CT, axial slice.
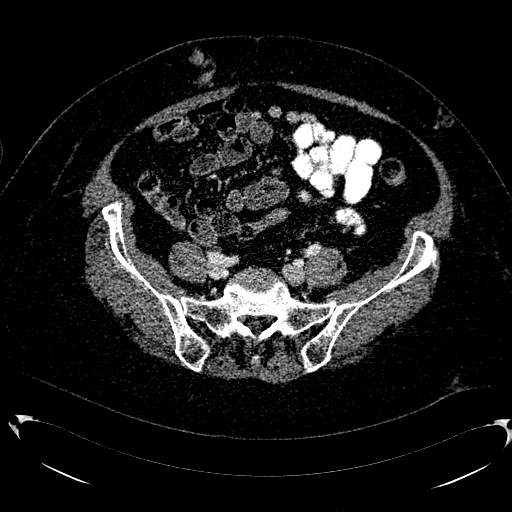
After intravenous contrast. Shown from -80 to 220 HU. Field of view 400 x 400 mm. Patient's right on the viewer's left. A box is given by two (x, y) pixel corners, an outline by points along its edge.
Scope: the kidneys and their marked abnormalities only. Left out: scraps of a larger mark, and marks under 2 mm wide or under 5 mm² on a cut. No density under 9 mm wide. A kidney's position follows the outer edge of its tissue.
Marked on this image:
No kidney is on this slice, which lies roughly 4 cm below the level of the kidneys.